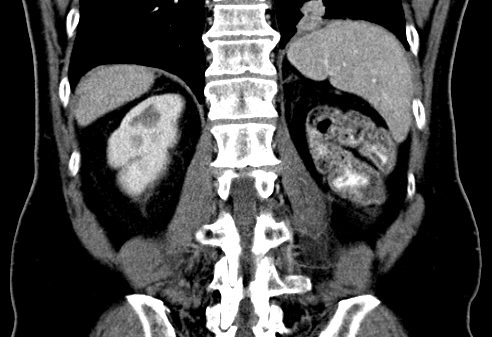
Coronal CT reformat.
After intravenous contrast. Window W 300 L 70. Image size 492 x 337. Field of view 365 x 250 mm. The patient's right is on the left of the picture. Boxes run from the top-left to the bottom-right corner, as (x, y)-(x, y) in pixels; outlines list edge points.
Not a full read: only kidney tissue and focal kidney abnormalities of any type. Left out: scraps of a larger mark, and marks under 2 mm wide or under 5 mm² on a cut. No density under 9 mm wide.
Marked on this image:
The right renal parenchyma is at (106, 93)-(185, 195). No left kidney on this image.
The right kidney shows no marked focal lesion here.